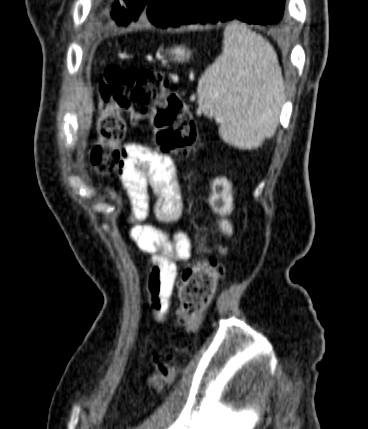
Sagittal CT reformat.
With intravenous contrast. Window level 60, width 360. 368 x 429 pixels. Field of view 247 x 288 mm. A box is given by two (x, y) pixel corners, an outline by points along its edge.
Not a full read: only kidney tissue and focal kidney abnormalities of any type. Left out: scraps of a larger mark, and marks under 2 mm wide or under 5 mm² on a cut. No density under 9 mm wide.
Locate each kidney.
Left kidney tissue: (209, 177)-(234, 236).
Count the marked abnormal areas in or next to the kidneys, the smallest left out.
Two.
- 0.8 x 0.6 cm abnormality of the left kidney, at (213, 196)-(225, 210).
- Abnormality of the left kidney, at (215, 184)-(224, 193); smaller than 5 mm in this plane.